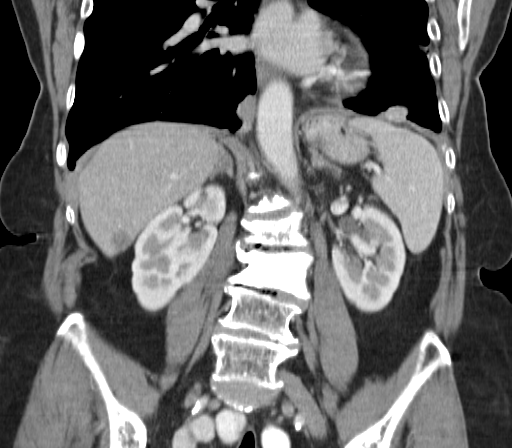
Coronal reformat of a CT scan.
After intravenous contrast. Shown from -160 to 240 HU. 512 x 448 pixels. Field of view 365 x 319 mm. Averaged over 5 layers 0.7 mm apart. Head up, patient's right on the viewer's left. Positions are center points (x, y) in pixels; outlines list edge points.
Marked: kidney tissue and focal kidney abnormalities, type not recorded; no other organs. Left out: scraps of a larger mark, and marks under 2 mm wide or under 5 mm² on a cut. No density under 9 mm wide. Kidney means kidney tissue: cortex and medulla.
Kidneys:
Right kidney tissue: outline (209, 186) (216, 186) (223, 191) (225, 198) (225, 212) (222, 220) (217, 225) (216, 241) (208, 260) (195, 279) (189, 284) (183, 286) (167, 305) (158, 310) (146, 309) (140, 303) (132, 287) (132, 264) (135, 259) (136, 242) (140, 234) (158, 213) (175, 204) (182, 205) (183, 217) (186, 219) (181, 228) (194, 231) (197, 225) (202, 224) (200, 223) (202, 219) (201, 214) (189, 212) (183, 206) (184, 201) (191, 192) (198, 189) (204, 189). Left kidney tissue: outline (367, 206) (375, 207) (382, 211) (396, 224) (403, 239) (405, 251) (404, 269) (398, 286) (389, 303) (383, 309) (377, 312) (366, 312) (360, 309) (346, 297) (339, 284) (332, 260) (332, 250) (335, 245) (343, 248) (346, 251) (353, 251) (355, 249) (352, 240) (354, 236) (360, 238) (363, 236) (363, 225) (361, 217) (364, 208).
| Finding and side | Description | Size on this cut | Attenuation | Position |
|---|---|---|---|---|
| abnormality, right kidney | only its edge is cut here | - | - | center (203, 195) |
The left kidney shows no marked abnormality here.